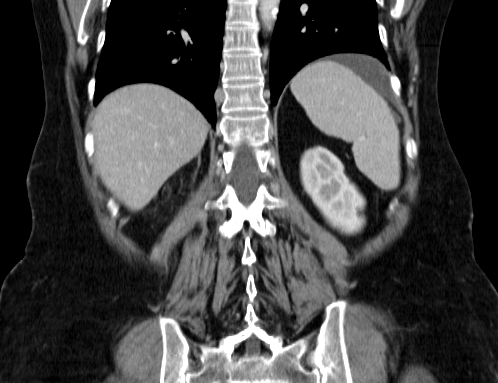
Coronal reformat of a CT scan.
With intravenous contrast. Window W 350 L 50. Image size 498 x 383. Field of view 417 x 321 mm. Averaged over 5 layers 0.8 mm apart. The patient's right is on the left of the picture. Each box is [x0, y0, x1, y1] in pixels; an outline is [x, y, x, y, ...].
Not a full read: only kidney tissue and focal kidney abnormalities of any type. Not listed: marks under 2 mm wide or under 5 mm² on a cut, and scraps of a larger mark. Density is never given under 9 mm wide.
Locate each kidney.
No right kidney on this image. Left kidney tissue: outline [316, 146, 323, 146, 329, 149, 337, 156, 343, 165, 346, 176, 350, 182, 355, 186, 364, 200, 363, 209, 360, 212, 360, 215, 363, 218, 363, 224, 362, 227, 357, 231, 353, 231, 349, 233, 347, 231, 343, 231, 333, 226, 327, 220, 303, 186, 301, 176, 301, 159, 303, 154, 308, 149, 311, 149].
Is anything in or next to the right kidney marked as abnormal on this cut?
No.
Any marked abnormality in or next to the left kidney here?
None to list on this cut.